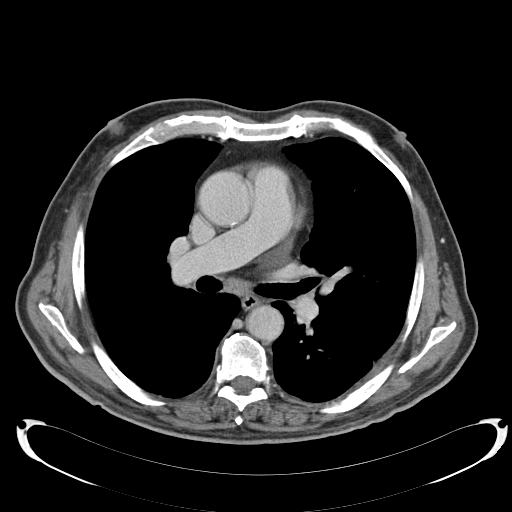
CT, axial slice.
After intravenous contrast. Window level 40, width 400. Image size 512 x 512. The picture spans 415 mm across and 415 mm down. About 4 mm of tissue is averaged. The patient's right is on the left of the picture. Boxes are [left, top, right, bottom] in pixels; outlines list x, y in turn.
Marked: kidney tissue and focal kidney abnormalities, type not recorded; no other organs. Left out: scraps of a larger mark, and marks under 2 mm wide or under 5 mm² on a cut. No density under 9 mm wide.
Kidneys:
The slice lies above the level of the kidneys, by about 18 cm; no kidney tissue is cut.